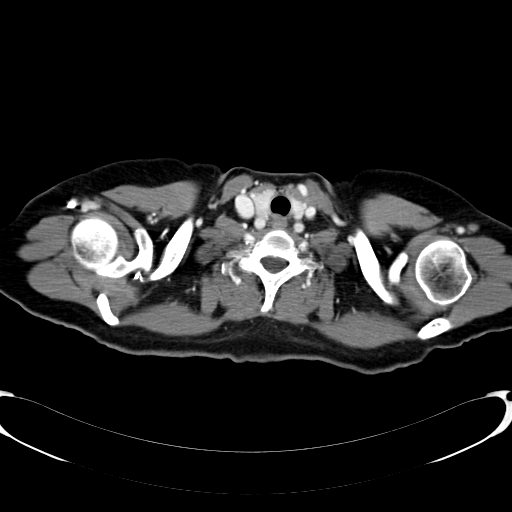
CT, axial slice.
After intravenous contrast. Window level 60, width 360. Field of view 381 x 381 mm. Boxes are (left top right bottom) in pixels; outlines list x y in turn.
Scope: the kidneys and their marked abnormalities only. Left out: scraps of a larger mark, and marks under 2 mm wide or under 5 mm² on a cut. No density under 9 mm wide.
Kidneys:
This slice is about 22 cm above the level of the kidneys and shows no kidney.